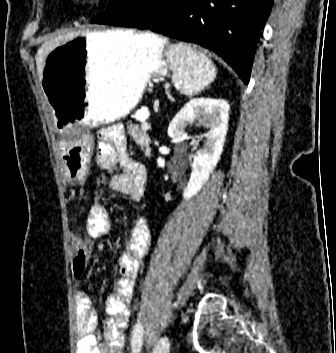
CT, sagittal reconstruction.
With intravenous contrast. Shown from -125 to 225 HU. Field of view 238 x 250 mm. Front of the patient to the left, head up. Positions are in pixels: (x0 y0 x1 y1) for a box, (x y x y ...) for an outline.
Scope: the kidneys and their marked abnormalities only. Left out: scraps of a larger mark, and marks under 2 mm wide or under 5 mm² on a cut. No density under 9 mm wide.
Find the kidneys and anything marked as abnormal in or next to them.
The left renal parenchyma is at (166 95 231 201).
No focal abnormality is marked in the left kidney on this image.